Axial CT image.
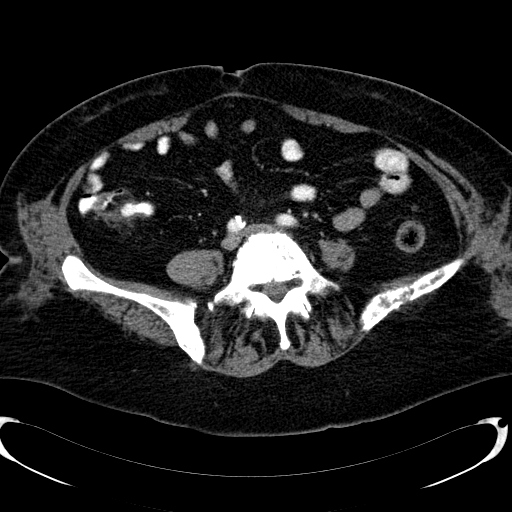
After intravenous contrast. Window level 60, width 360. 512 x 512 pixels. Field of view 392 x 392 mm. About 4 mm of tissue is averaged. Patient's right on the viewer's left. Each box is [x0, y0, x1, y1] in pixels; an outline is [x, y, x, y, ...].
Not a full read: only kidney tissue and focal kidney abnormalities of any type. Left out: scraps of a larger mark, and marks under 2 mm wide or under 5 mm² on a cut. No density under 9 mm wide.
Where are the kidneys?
The slice lies below the level of the kidneys, by roughly 5 cm; no kidney tissue is cut.
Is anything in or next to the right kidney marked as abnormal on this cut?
No.
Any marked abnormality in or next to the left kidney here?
No.